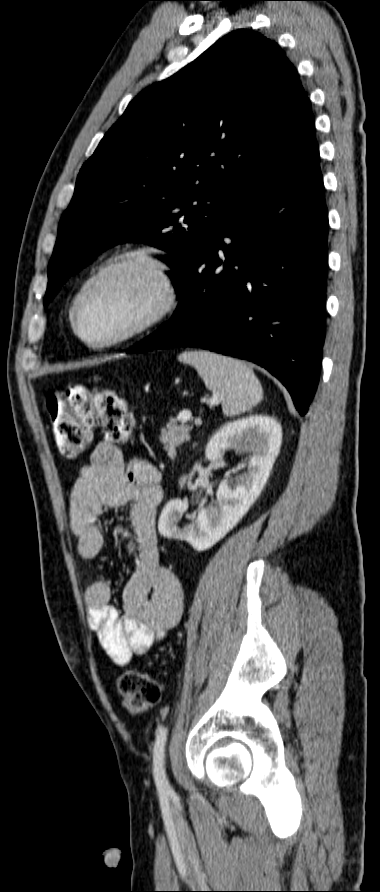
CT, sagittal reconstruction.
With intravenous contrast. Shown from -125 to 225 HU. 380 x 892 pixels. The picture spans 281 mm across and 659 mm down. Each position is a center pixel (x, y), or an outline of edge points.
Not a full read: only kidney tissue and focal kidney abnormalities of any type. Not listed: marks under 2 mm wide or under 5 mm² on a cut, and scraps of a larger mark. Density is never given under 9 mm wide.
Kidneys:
Left kidney tissue: outline (254, 414) (271, 415) (272, 419) (277, 422) (282, 431) (282, 445) (280, 447) (279, 455) (273, 465) (271, 475) (263, 491) (257, 497) (245, 516) (216, 545) (200, 553) (193, 549) (192, 546) (186, 541) (178, 541) (173, 538) (165, 538) (161, 536) (158, 530) (158, 521) (165, 504) (169, 500) (183, 500) (183, 514) (180, 517) (178, 523) (180, 528) (184, 528) (188, 525) (191, 516) (194, 516) (199, 511) (202, 504) (210, 502) (215, 497) (220, 484) (226, 478) (227, 475) (239, 475) (246, 470) (246, 466) (251, 457) (247, 451) (240, 452) (237, 451) (234, 447) (233, 447) (226, 453) (222, 467) (218, 465) (210, 465) (204, 459) (204, 451) (209, 441) (217, 431) (235, 421) (249, 418).
No focal abnormality is marked in the left kidney on this image.